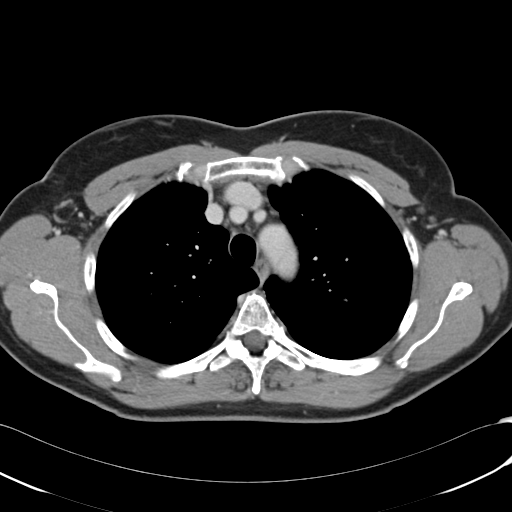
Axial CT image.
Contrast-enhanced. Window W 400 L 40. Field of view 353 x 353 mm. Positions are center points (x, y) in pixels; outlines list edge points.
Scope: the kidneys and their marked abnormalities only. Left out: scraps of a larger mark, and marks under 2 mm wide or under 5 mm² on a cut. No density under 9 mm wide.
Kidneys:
This slice is roughly 20 cm above the level of the kidneys and shows no kidney.